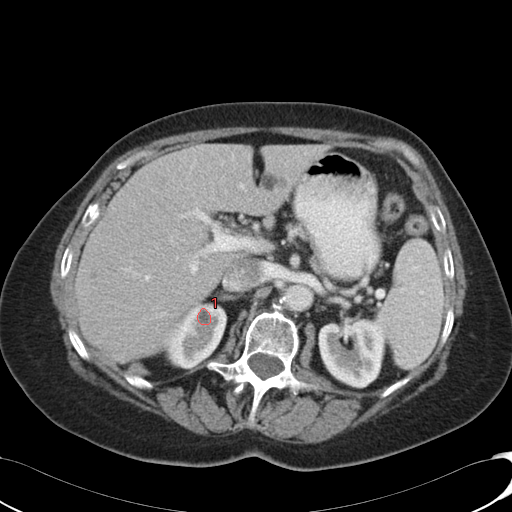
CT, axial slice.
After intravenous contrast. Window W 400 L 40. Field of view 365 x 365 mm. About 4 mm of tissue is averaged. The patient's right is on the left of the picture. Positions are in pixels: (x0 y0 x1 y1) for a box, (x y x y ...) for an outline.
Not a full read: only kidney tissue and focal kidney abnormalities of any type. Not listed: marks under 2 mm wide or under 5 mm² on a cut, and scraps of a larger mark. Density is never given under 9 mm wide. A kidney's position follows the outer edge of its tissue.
Right kidney tissue: outline (205 304 215 304 216 306 220 307 226 314 226 327 219 345 205 361 197 365 195 368 184 369 180 366 174 365 168 358 167 352 168 341 170 340 171 334 189 311 194 307 204 306); the slice crosses its upper pole. Left kidney tissue: outline (359 320 372 321 373 323 379 325 381 328 382 340 384 344 382 365 380 366 379 375 372 383 366 387 363 387 362 389 349 386 348 384 335 379 328 372 328 370 325 368 323 360 321 359 319 344 320 330 324 325 337 324 340 327 341 327 342 325 351 325 355 321).
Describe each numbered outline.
1. 10 x 7 mm focal abnormality of the right kidney, anterior part.